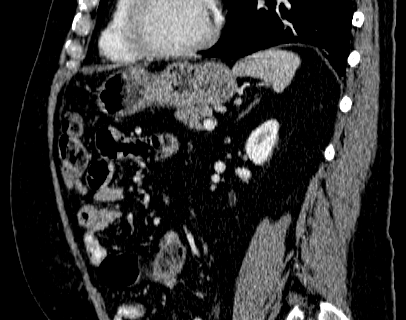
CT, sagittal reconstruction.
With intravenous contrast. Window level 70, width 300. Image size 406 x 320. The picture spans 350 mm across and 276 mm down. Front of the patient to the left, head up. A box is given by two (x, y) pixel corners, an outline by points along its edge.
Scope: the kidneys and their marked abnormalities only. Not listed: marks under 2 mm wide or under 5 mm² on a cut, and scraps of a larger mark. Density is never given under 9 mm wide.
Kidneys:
Left kidney tissue: outline (269, 118) (273, 118) (277, 122) (279, 122) (278, 139) (276, 141) (271, 156) (268, 158) (268, 160) (264, 164) (260, 165) (254, 164) (246, 153) (245, 150) (246, 141) (249, 138) (251, 132) (262, 122) (265, 122).
No focal lesion is recorded in the left kidney on this cut.